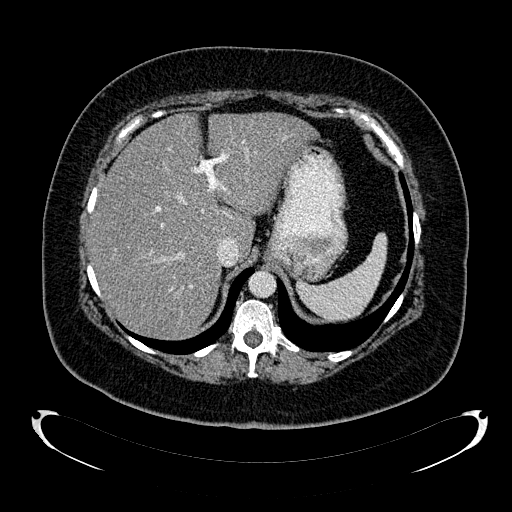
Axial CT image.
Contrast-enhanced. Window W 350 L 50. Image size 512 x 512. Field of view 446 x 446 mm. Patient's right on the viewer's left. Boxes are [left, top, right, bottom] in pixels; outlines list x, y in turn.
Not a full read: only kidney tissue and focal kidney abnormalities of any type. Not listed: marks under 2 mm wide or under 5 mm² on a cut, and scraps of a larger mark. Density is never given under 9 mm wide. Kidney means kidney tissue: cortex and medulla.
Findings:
This slice is roughly 4 cm above the level of the kidneys and shows no kidney.